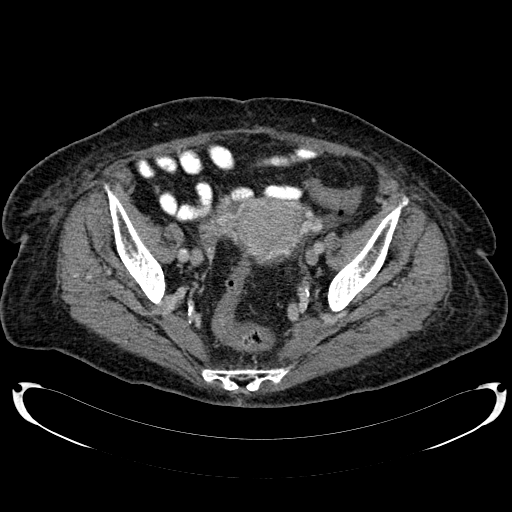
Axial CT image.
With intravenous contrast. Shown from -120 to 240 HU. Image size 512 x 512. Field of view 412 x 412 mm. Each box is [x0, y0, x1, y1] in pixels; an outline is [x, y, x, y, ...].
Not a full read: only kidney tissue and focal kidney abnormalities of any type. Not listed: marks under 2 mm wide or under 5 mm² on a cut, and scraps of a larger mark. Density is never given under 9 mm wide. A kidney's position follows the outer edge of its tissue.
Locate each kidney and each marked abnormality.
This slice is roughly 11 cm below the level of the kidneys and shows no kidney.